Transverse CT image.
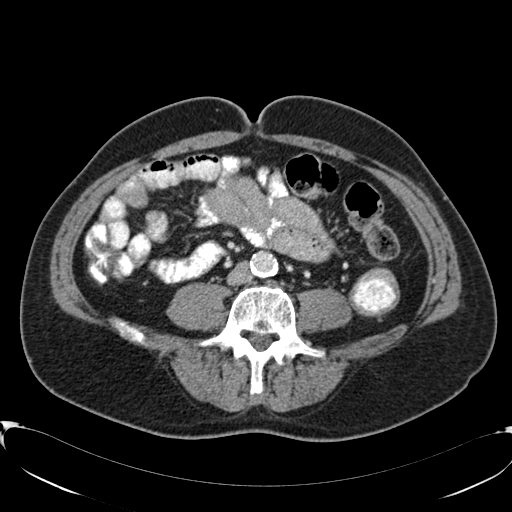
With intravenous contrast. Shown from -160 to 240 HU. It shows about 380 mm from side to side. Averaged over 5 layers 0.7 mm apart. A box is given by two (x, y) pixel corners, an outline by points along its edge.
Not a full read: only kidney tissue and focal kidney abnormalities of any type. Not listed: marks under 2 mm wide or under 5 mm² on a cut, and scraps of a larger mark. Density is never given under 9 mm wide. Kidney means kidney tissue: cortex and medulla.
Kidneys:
The slice lies below the level of the kidney, by less than 3 cm; no kidney tissue is cut.